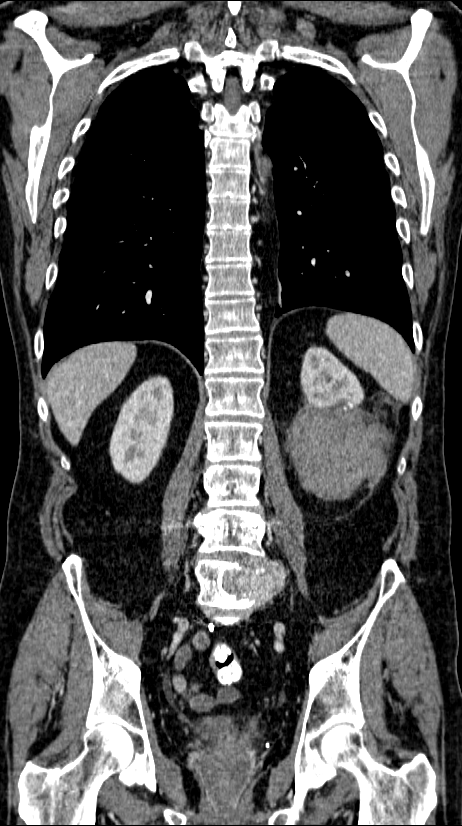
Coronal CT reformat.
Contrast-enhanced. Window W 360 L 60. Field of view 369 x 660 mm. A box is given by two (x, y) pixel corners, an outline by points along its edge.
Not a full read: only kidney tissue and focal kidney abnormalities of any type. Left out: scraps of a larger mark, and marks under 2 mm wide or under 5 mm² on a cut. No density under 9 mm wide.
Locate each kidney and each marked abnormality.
Right kidney tissue: (108, 374)-(176, 485). Left kidney tissue: in two parts, outline (313, 346) (324, 347) (333, 355) (335, 355) (347, 368) (351, 370) (364, 393) (361, 402) (363, 407) (362, 408) (349, 408) (348, 405) (352, 401) (351, 400) (340, 400) (336, 404) (331, 404) (329, 406) (308, 406) (309, 402) (301, 387) (301, 368) (305, 353) (310, 347) and outline (378, 396) (390, 396) (394, 400) (395, 404) (393, 404) (391, 406) (378, 406) (375, 403).
8.6 x 8.4 cm focal lesion of the left kidney, outline (338, 400) (352, 400) (347, 406) (348, 407) (361, 407) (364, 411) (377, 411) (379, 413) (385, 414) (382, 421) (387, 430) (386, 439) (383, 443) (384, 457) (386, 459) (385, 475) (379, 479) (376, 484) (368, 484) (367, 479) (363, 479) (361, 484) (355, 488) (356, 488) (347, 499) (324, 499) (304, 486) (304, 484) (301, 481) (298, 469) (290, 460) (289, 455) (292, 454) (288, 452) (288, 445) (291, 437) (288, 435) (288, 430) (291, 427) (293, 419) (298, 414) (299, 411) (305, 406) (328, 406) (330, 404) (335, 404).
No focal lesion is recorded in the right kidney on this cut.